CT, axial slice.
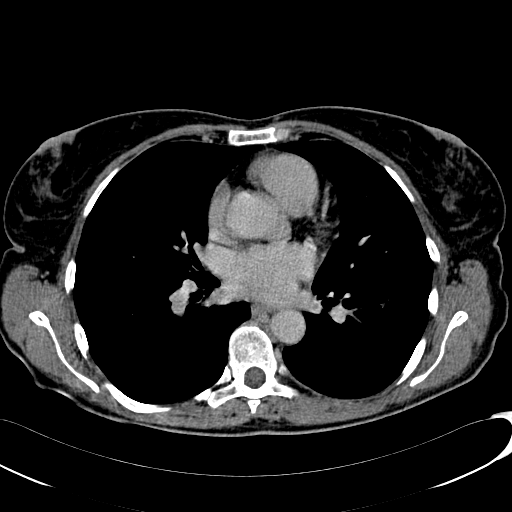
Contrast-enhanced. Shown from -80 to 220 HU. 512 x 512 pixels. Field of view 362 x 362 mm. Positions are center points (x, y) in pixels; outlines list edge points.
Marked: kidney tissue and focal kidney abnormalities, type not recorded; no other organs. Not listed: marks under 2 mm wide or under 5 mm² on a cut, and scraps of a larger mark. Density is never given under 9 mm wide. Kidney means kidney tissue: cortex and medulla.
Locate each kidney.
No kidney is on this slice, which lies about 9 cm above the level of the kidneys.
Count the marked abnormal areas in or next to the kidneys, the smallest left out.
None.